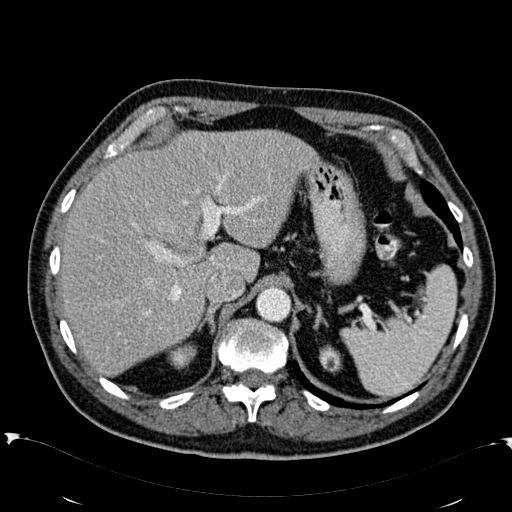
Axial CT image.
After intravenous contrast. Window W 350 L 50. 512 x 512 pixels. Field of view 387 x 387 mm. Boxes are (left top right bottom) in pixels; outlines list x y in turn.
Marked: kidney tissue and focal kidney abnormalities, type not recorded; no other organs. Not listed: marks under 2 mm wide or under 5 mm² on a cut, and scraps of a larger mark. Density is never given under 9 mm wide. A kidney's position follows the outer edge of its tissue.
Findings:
The right renal parenchyma is at (169 345 199 369); the slice crosses its upper pole. Left kidney tissue: (318 346 342 372), at the level of its upper pole.
8 by 7 mm focal abnormality of the left kidney, at (325 357 337 370).
No focal abnormality is recorded in the right kidney on this cut.